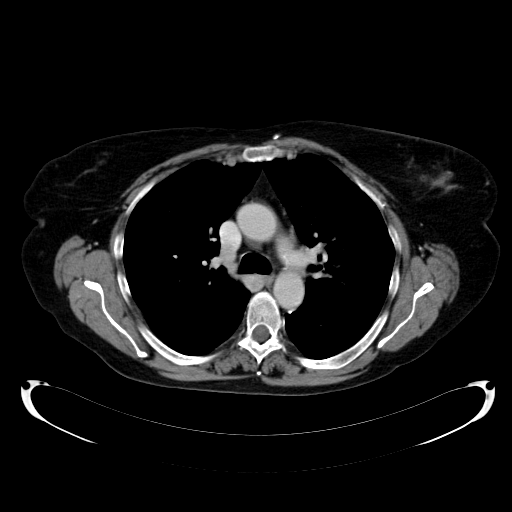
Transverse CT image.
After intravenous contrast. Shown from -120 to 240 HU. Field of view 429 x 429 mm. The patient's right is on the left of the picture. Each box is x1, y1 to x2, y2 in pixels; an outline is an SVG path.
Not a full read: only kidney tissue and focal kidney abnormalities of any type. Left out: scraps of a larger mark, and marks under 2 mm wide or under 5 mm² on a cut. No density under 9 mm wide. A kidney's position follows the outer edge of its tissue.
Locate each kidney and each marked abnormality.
The slice lies above the level of the kidney, by roughly 16 cm; no kidney tissue is cut.